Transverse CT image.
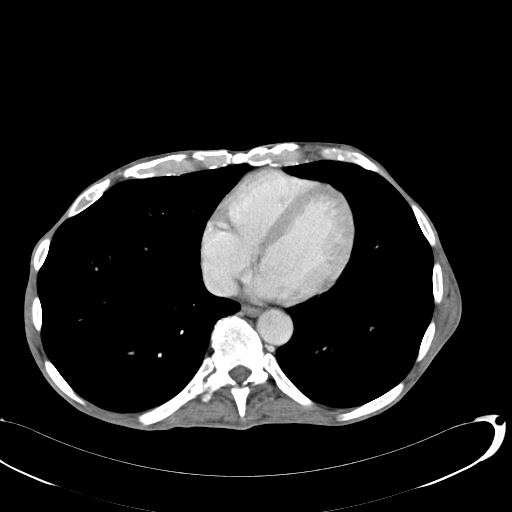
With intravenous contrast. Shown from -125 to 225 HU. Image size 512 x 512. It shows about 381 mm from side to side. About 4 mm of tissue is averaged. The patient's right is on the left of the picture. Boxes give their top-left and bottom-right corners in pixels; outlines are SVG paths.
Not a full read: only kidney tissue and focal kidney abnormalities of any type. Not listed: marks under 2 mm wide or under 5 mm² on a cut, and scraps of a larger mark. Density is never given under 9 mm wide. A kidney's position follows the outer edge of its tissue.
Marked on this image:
No kidney is on this slice, which lies about 13 cm above the level of the kidney.